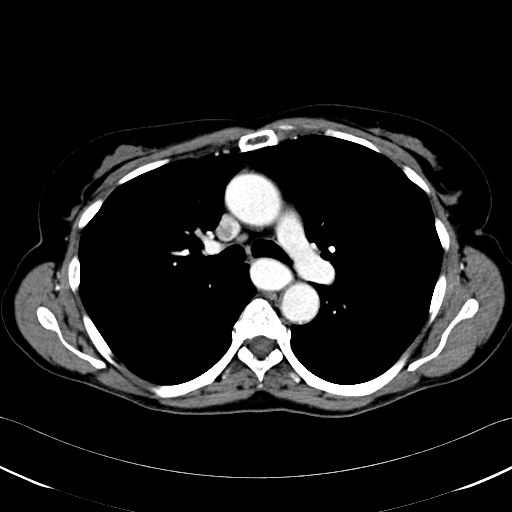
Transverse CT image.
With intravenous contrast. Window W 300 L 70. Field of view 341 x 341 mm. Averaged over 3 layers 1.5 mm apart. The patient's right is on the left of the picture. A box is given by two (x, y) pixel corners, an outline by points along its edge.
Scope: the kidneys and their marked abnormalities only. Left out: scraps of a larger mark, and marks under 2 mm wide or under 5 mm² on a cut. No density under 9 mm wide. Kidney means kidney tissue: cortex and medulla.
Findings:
This slice is about 13 cm above the level of the kidneys and shows no kidney.